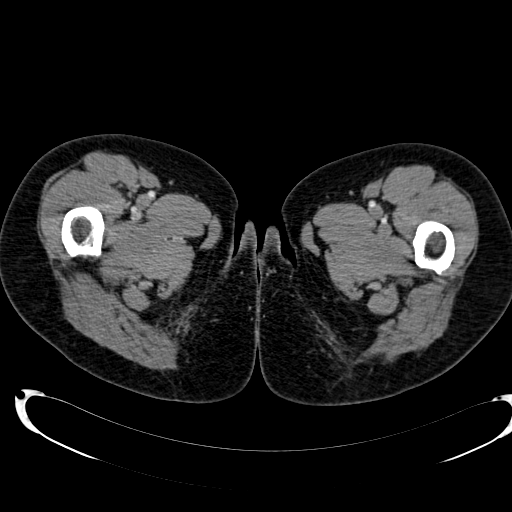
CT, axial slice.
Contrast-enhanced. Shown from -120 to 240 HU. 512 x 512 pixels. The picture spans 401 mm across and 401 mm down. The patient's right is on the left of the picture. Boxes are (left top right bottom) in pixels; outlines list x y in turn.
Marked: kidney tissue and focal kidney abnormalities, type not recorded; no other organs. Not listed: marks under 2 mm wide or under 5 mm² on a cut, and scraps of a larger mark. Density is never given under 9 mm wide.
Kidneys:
This slice is roughly 22 cm below the level of the kidneys and shows no kidney.